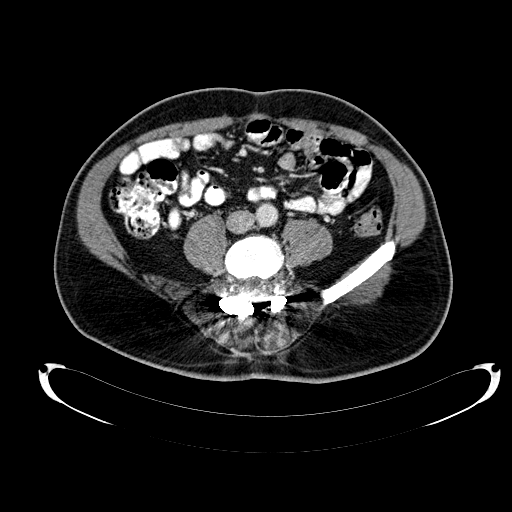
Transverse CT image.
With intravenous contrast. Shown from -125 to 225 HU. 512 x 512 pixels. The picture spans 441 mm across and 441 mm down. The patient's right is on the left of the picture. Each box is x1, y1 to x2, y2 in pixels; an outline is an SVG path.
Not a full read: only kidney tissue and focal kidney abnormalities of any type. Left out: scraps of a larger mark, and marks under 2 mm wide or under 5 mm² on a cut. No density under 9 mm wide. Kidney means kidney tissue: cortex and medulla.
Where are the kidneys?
The slice lies below the level of the kidneys, by roughly 3 cm; no kidney tissue is cut.
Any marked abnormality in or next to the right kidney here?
No.
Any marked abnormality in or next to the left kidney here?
No.